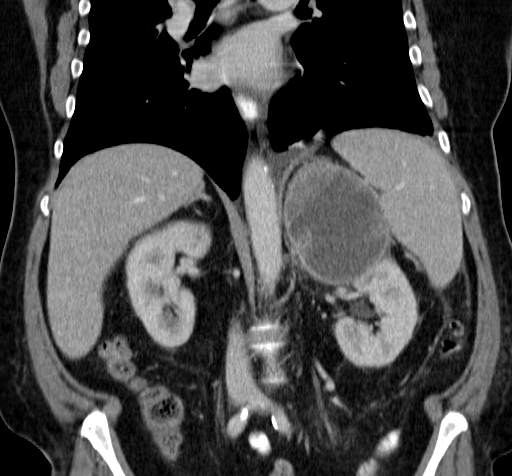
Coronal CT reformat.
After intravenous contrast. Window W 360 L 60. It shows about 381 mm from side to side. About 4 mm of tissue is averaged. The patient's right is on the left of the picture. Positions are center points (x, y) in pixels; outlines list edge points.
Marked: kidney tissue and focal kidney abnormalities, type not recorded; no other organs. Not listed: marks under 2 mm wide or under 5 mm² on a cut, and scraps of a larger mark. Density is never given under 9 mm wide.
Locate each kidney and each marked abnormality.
Right kidney tissue: outline (179, 222) (196, 224) (198, 226) (206, 228) (210, 236) (210, 243) (205, 255) (202, 258) (195, 259) (180, 252) (177, 253) (174, 258) (173, 271) (175, 276) (180, 286) (190, 291) (194, 297) (196, 308) (195, 326) (189, 339) (182, 347) (178, 347) (175, 349) (165, 349) (161, 347) (152, 338) (141, 320) (137, 316) (132, 306) (127, 286) (126, 266) (129, 256) (133, 249) (144, 238). Left kidney tissue: outline (383, 262) (391, 262) (395, 264) (408, 280) (417, 301) (417, 323) (414, 329) (413, 337) (393, 363) (384, 367) (363, 368) (356, 366) (345, 357) (336, 339) (335, 325) (338, 319) (350, 318) (364, 324) (373, 335) (374, 335) (380, 329) (380, 324) (384, 312) (376, 309) (370, 299) (365, 294) (361, 294) (356, 289) (355, 285) (362, 276) (364, 276) (367, 272) (370, 272) (378, 264).
The right kidney has a focal lesion of 5 by 4 mm, medial part, at center (194, 244). Mass next to the left kidney, 99 by 73 mm, outline (320, 156) (324, 156) (333, 163) (338, 163) (365, 179) (374, 190) (384, 214) (386, 232) (383, 251) (370, 265) (365, 274) (347, 287) (339, 287) (332, 284) (319, 282) (317, 278) (312, 276) (309, 271) (305, 268) (293, 246) (284, 219) (287, 194) (293, 180) (306, 161); more likely arising from the adrenal gland than from the kidney; about 30 HU inside, lower than the kidney tissue beside it (about 95 HU).